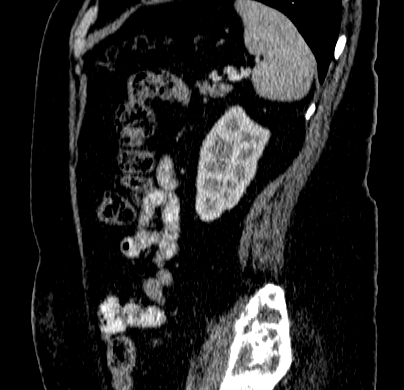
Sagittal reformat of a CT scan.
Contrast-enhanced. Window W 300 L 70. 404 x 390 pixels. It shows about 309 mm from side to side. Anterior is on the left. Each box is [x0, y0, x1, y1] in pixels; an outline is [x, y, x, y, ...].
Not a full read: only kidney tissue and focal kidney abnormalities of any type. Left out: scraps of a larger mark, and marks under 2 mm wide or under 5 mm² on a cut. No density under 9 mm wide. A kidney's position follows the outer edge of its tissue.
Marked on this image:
Left kidney tissue: [193, 104, 272, 223].
The left kidney shows no marked focal abnormality here.